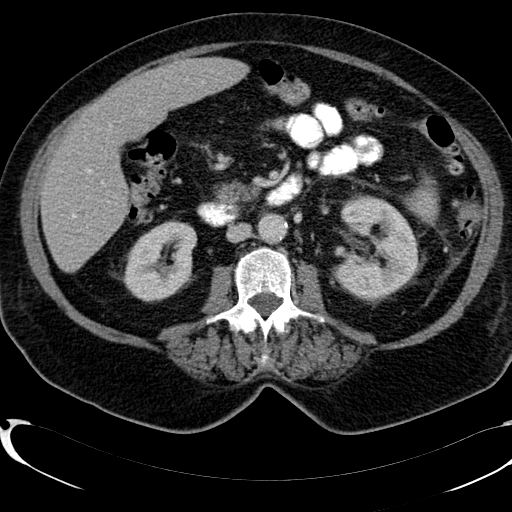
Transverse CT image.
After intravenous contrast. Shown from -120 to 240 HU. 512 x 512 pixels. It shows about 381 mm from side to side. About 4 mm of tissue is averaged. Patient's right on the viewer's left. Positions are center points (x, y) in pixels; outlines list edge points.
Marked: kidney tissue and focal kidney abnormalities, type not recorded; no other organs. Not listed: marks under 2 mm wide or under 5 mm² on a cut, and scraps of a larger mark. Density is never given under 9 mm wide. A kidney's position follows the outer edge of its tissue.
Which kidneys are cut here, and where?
Right kidney tissue: outline (168, 222) (188, 224) (189, 226) (194, 228) (196, 232) (197, 242) (195, 249) (192, 251) (191, 278) (177, 292) (172, 294) (171, 296) (166, 297) (163, 300) (150, 302) (145, 301) (137, 297) (126, 285) (125, 271) (126, 265) (128, 264) (129, 253) (132, 247) (136, 244) (136, 242) (142, 235) (147, 234) (153, 228), at the level of its lower pole. Left kidney tissue: outline (357, 199) (378, 199) (391, 204) (406, 219) (411, 230) (413, 231) (415, 241) (417, 242) (418, 247) (417, 273) (403, 288) (397, 290) (395, 293) (389, 294) (388, 296) (375, 298) (374, 300) (361, 300) (354, 294) (349, 293) (339, 284) (339, 282) (336, 280) (335, 275) (333, 274) (333, 269) (336, 266) (338, 266) (340, 263) (343, 263) (345, 259) (349, 258) (353, 258) (358, 265) (368, 263) (369, 265) (383, 267) (386, 265) (387, 262) (387, 260) (376, 251) (376, 245) (379, 245) (382, 242) (380, 239) (386, 236) (383, 228) (378, 224) (375, 224) (374, 226) (359, 226) (358, 223) (349, 224) (345, 222) (343, 219) (343, 208) (345, 204).
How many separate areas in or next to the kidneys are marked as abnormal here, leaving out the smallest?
None to list on this cut.
No lesion is recorded in the right kidney on this cut.